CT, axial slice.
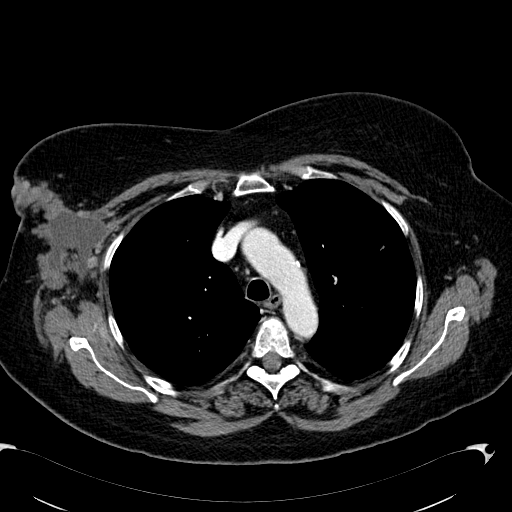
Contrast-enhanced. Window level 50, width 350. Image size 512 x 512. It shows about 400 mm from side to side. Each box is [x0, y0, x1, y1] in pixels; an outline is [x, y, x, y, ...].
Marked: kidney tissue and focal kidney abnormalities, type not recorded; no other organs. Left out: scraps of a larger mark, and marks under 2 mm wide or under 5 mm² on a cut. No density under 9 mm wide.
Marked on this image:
The slice lies above the level of the kidneys, by roughly 18 cm; no kidney tissue is cut.